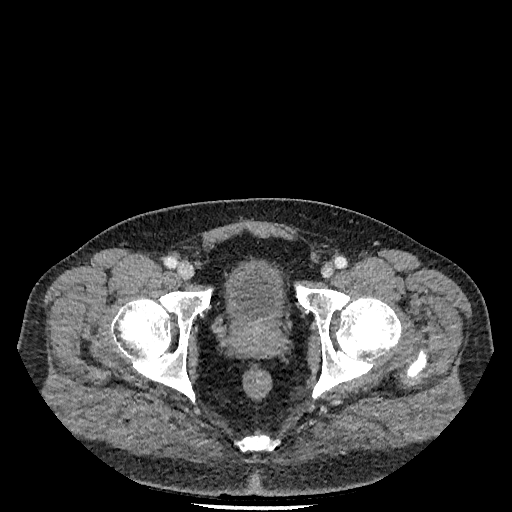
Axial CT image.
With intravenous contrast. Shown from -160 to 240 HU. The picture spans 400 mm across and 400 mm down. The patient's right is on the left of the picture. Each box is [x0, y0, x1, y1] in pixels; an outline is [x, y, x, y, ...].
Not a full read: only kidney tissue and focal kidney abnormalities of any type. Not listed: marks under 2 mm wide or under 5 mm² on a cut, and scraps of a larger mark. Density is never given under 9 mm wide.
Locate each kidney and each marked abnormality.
The slice lies below the level of the kidney, by about 16 cm; no kidney tissue is cut.